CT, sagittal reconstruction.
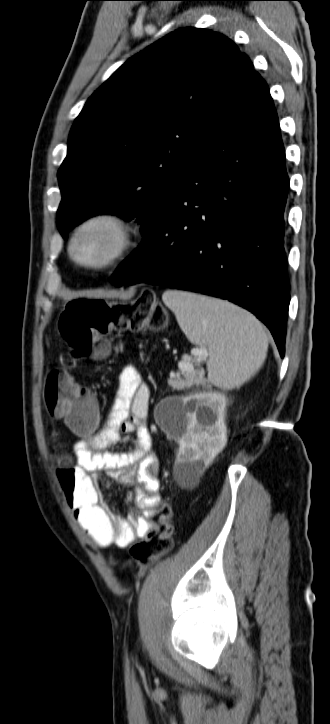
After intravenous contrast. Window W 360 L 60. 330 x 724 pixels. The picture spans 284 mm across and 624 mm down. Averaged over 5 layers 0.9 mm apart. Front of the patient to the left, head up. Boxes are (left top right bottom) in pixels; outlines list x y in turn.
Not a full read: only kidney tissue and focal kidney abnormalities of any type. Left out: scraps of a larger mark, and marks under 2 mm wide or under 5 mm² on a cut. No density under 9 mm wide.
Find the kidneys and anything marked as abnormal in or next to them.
Left kidney tissue: outline (207 392 222 394 227 399 226 420 228 425 228 442 225 448 212 463 201 481 198 482 200 472 205 469 205 465 203 462 187 459 184 456 182 457 181 462 174 464 174 460 177 453 176 441 179 440 187 432 188 424 190 422 188 413 195 411 198 423 205 427 211 426 216 422 216 413 213 410 207 406 200 406 196 408 197 401 194 399 185 403 182 400 183 397).
55 x 40 mm focal lesion of the left kidney, anterior part, outline (172 395 178 395 182 398 185 403 191 399 197 400 197 408 199 406 208 406 216 412 216 423 209 427 203 427 199 425 196 419 196 413 193 411 188 414 190 417 190 423 188 425 187 433 178 441 168 440 157 425 153 414 156 404 166 397); mean about 15 HU, close to water in density, lower than the kidney tissue beside it (about 95 HU).
Focal lesion of the left kidney, anterior lower third, 30 x 28 mm, outline (182 456 185 456 188 459 202 461 205 464 205 470 200 474 198 483 194 489 192 490 181 489 174 479 173 467 176 463 178 463 182 459 181 457); mean about 20 HU, darker than the nearby kidney tissue (about 85 HU).